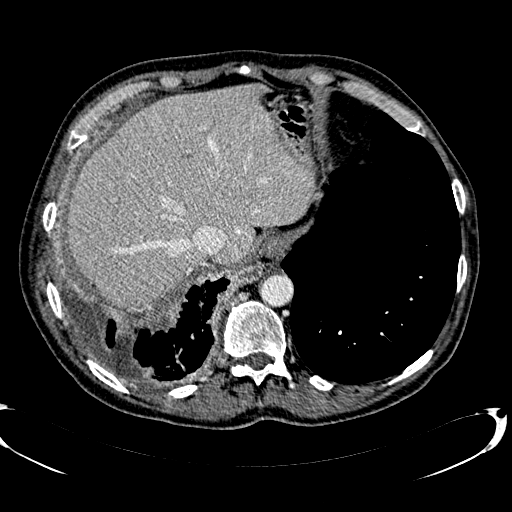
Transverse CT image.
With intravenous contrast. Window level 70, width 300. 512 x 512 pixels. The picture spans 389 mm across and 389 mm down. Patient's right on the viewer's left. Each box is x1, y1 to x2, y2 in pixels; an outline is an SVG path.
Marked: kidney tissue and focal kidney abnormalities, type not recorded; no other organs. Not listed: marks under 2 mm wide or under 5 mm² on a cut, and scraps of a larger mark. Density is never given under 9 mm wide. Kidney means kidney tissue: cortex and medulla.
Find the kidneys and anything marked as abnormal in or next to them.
The slice lies above the level of the kidney, by roughly 3 cm; no kidney tissue is cut.